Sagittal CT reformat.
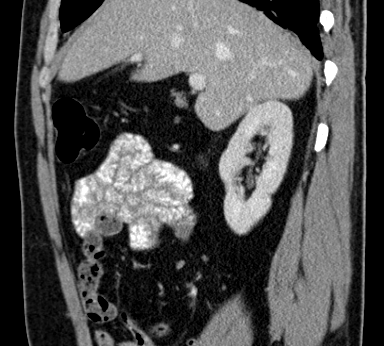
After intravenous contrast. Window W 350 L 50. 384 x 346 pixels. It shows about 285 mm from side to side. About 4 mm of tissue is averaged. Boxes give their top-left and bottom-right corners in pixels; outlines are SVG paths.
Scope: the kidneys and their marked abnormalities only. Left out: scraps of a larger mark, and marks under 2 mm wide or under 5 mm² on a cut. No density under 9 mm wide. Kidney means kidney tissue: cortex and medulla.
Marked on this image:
Right kidney tissue: x1=218 y1=99 x2=294 y2=236.
No focal abnormality is marked in the right kidney on this image.